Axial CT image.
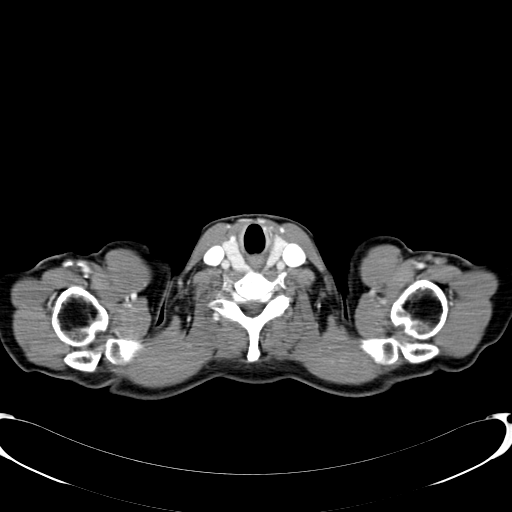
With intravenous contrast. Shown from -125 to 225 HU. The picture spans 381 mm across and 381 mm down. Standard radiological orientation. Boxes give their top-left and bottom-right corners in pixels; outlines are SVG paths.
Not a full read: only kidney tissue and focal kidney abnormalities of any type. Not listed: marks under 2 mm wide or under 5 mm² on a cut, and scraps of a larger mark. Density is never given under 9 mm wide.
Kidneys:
No kidney is on this slice, which lies about 30 cm above the level of the kidneys.